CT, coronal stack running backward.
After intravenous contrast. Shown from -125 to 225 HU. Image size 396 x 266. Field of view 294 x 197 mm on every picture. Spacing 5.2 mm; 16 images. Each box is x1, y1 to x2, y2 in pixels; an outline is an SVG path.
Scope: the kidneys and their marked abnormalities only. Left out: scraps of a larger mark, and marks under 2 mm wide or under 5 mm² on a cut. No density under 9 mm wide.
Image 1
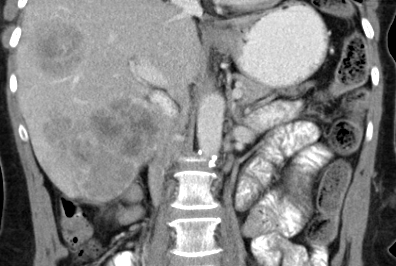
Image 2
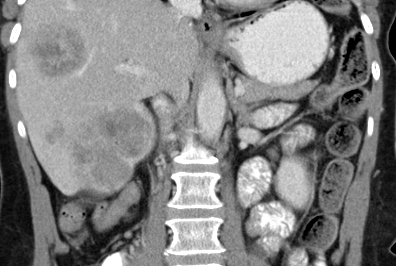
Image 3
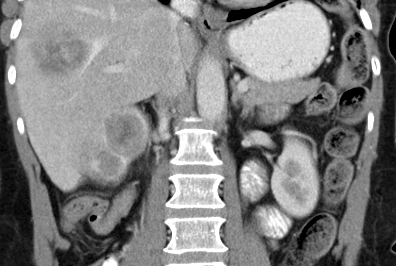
The left kidney comes into view on image 2. On image 3, left kidney x1=270 y1=129 x2=321 y2=219. Images 1 to 3: no focal lesion recorded.
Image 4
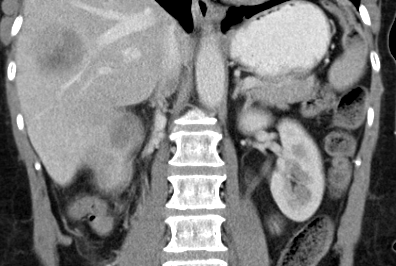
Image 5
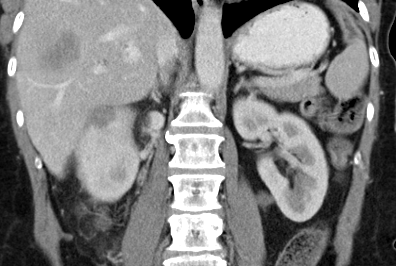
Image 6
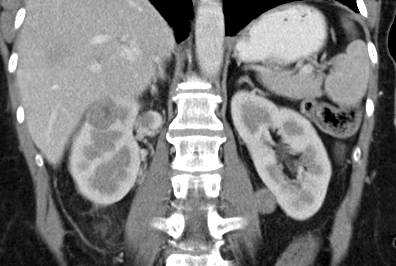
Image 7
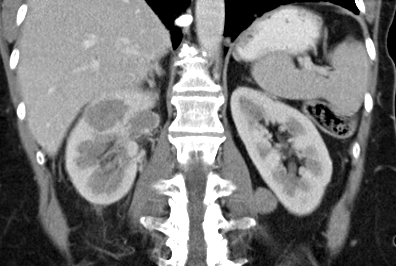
Right kidney: first seen on image 4. On image 7, right kidney x1=64 y1=89 x2=156 y2=210 and left kidney x1=229 y1=84 x2=334 y2=217. A focal lesion on the right continues beyond image 7.
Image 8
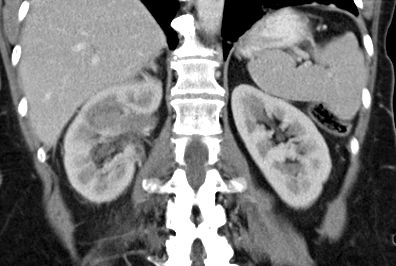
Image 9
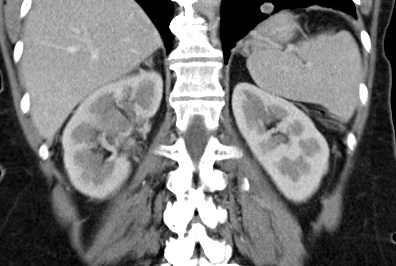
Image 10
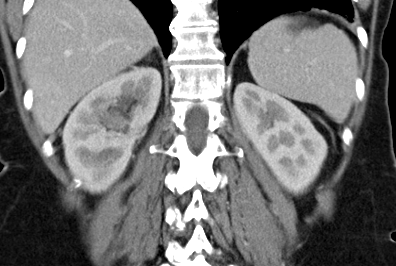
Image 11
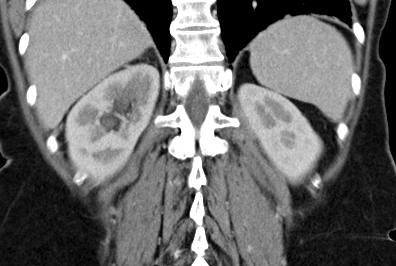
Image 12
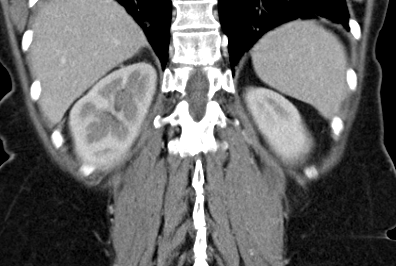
On image 8, right kidney x1=62 y1=76 x2=164 y2=206 and left kidney x1=229 y1=82 x2=333 y2=210. 31 x 22 mm focal lesion of the right kidney, anterior mid portion, seen from image 5 to 9; on image 7 it is at x1=85 y1=97 x2=127 y2=132; average density 65 HU, lower than the kidney tissue beside it (about 120 HU).
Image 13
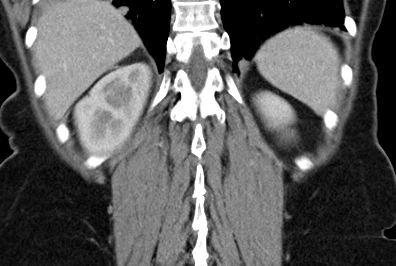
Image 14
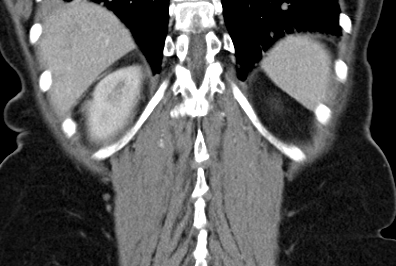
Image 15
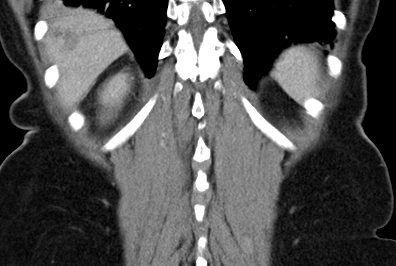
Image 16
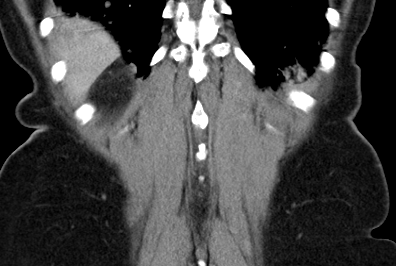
Image 14: right kidney x1=85 y1=65 x2=145 y2=144. Focal lesion of the right kidney, posterolateral part, at the junction of the mid portion and upper pole, 6 x 3 mm, seen from image 13 to 14; on image 14 it is at x1=84 y1=94 x2=94 y2=100. Left kidney: last seen on image 13. Right kidney: last seen on image 15.
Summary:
The right kidney measures about 12 cm from pole to pole (tissue volume about 170 mL), with two marked focal lesions.
Left kidney: about 12 cm long, about 160 mL of kidney tissue, no marked focal lesions.